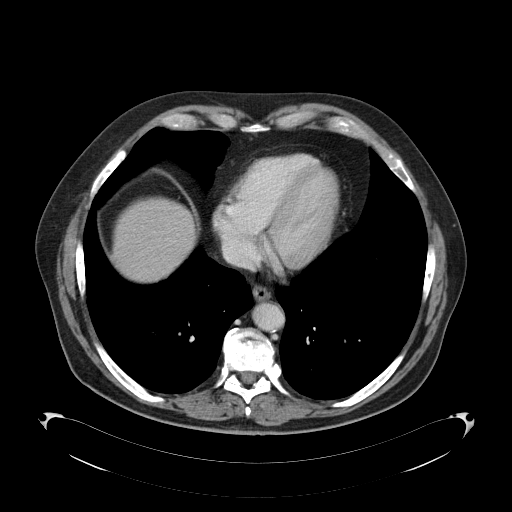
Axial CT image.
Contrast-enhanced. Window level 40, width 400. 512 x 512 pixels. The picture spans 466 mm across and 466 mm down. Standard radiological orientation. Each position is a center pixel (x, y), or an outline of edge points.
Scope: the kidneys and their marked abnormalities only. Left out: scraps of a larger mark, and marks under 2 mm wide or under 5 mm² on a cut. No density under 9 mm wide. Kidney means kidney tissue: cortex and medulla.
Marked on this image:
No kidney is on this slice, which lies about 11 cm above the level of the kidneys.